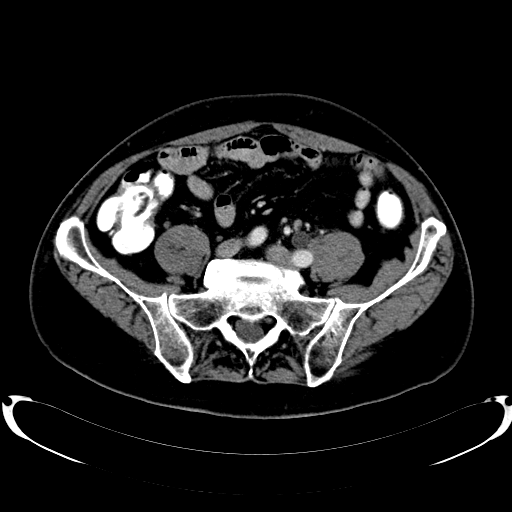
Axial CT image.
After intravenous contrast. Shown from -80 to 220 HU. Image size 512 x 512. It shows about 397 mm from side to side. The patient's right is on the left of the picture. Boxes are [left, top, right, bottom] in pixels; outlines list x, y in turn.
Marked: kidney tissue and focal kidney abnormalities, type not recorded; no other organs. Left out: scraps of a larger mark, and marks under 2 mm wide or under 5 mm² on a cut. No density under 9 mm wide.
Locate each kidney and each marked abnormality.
The slice lies below the level of the kidneys, by roughly 5 cm; no kidney tissue is cut.